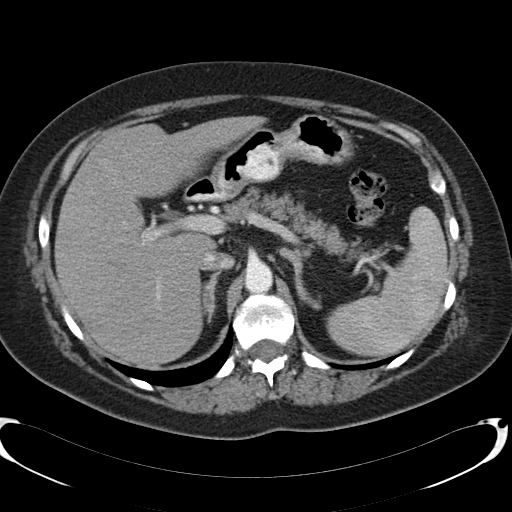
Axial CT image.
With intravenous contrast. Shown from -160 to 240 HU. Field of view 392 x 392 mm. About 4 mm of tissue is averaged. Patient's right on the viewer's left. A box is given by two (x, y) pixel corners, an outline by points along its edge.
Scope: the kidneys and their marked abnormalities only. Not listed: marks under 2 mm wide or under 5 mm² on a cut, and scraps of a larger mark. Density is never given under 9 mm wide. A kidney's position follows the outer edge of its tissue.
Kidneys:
This slice is less than 3 cm above the level of the kidneys and shows no kidney.